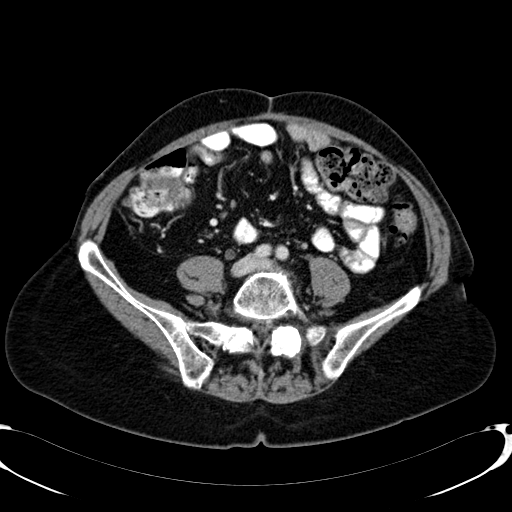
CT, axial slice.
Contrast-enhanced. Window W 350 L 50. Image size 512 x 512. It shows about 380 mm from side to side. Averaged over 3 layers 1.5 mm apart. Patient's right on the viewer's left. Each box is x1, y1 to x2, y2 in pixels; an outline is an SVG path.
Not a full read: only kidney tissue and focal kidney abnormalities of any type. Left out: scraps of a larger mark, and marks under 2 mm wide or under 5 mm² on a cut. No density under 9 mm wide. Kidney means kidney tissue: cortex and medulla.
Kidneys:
This slice is about 4 cm below the level of the kidneys and shows no kidney.